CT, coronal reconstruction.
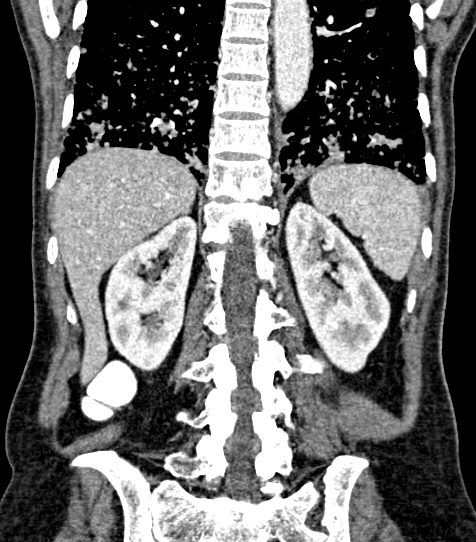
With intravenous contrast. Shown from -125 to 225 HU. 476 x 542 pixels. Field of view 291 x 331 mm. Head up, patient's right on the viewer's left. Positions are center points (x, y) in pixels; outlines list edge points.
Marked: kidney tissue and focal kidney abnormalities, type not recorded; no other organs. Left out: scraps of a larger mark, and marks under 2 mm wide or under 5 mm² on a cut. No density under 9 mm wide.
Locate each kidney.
Right kidney tissue: outline (179, 218) (190, 219) (196, 223) (197, 228) (196, 247) (193, 255) (190, 279) (186, 290) (185, 311) (183, 321) (173, 345) (160, 365) (156, 369) (141, 369) (121, 355) (110, 338) (108, 321) (105, 314) (105, 291) (117, 261) (127, 251) (153, 237) (166, 225). Left kidney tissue: outline (298, 203) (307, 203) (315, 207) (337, 224) (337, 226) (347, 235) (348, 239) (358, 250) (364, 259) (373, 278) (384, 292) (389, 301) (389, 321) (383, 336) (369, 355) (363, 367) (358, 371) (345, 371) (338, 367) (329, 358) (327, 353) (314, 335) (311, 326) (307, 320) (307, 316) (304, 312) (301, 299) (299, 297) (298, 286) (294, 277) (293, 265) (291, 263) (291, 259) (288, 252) (288, 218) (291, 211).
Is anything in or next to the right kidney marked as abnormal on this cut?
No. No focal abnormality is recorded in the right kidney on this cut.
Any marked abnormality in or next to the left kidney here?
No. No focal abnormality is marked in the left kidney on this image.